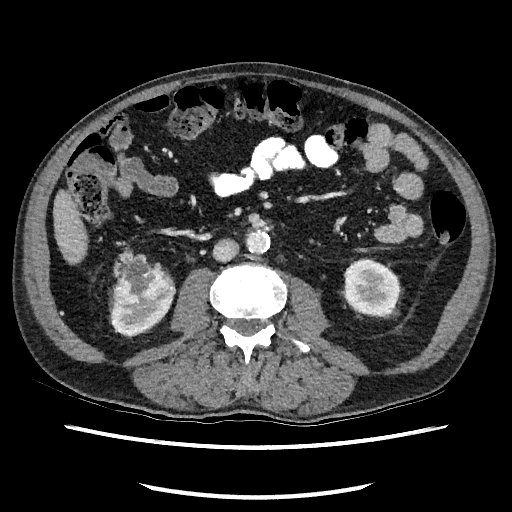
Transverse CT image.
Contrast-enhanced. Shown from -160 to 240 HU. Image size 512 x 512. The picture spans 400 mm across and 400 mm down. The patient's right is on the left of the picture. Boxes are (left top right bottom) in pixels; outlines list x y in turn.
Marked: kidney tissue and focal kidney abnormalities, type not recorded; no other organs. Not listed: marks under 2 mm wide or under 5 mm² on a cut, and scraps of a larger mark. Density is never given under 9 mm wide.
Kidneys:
Right kidney tissue: in two parts, outline (137 256 145 257 143 259 151 266 163 269 172 279 175 293 169 310 158 323 140 334 123 335 114 328 111 316 112 298 120 278 131 285 130 291 133 294 138 294 145 290 155 278 155 275 149 271 149 268 145 264 139 259 136 259) and (118 251 138 264), cut through its lower third. Left kidney tissue: (342 257 403 319), cut through its lower third.
The right kidney has a focal abnormality of 3.0 x 2.7 cm, anterior part, at (118 258 156 295); average density 35 HU, darker than the nearby kidney tissue (about 140 HU).
No focal abnormality is recorded in the left kidney on this cut.